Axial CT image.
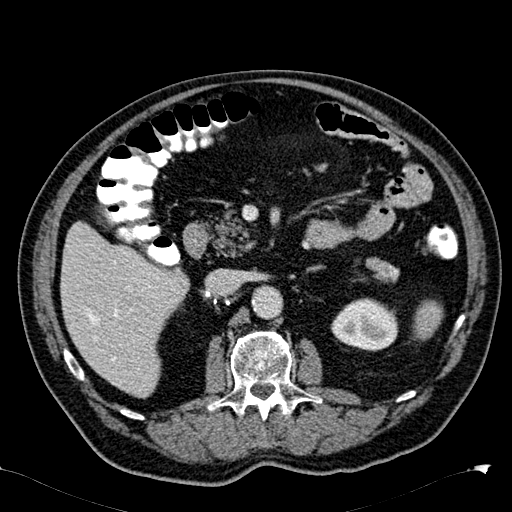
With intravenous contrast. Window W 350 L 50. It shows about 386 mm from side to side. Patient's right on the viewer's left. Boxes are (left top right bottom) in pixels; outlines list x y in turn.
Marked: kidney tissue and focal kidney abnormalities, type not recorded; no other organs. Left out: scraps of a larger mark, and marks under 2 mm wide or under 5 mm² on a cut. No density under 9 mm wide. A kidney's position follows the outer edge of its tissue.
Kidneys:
No right kidney on this image. Left kidney tissue: outline (358 300 371 300 378 302 379 304 385 306 390 312 393 313 395 321 397 322 397 337 386 348 379 350 367 350 357 348 356 346 348 345 338 340 336 335 333 333 332 325 334 318 340 313 341 310 344 309 345 306), cut through its upper third.
No focal abnormality is marked in the left kidney on this image.